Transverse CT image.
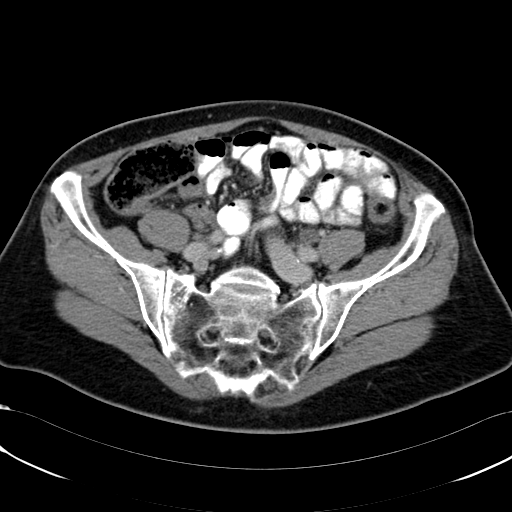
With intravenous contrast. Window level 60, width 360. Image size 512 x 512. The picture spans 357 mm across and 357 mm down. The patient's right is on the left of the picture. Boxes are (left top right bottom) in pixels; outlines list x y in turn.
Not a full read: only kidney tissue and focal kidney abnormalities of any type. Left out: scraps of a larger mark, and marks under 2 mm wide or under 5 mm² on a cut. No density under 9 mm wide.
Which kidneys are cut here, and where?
This slice is about 4 cm below the level of the kidneys and shows no kidney.
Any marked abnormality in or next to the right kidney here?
No.
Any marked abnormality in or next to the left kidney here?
No.